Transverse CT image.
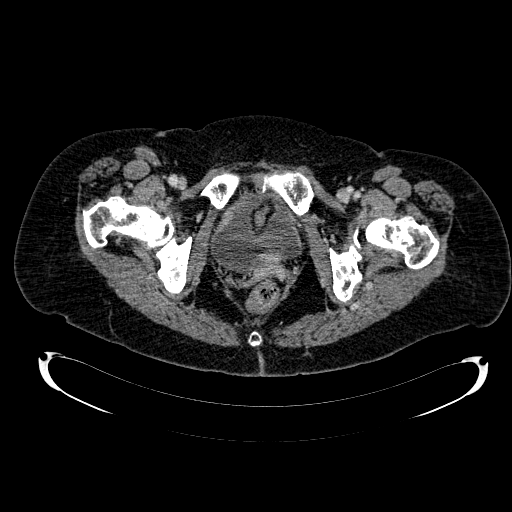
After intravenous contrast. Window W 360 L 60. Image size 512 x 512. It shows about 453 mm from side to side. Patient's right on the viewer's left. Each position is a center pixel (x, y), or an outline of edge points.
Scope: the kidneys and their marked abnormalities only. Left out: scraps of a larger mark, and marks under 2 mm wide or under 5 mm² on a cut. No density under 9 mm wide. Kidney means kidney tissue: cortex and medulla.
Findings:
No kidney is on this slice, which lies about 17 cm below the level of the kidneys.